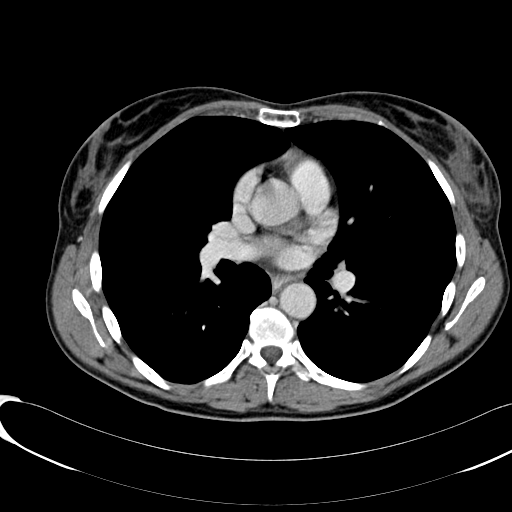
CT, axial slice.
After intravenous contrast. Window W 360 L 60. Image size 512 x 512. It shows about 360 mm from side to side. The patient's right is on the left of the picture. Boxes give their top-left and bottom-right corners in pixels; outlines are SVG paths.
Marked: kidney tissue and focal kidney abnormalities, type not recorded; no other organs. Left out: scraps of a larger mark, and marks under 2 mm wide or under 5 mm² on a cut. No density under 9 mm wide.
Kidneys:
This slice is about 11 cm above the level of the kidneys and shows no kidney.